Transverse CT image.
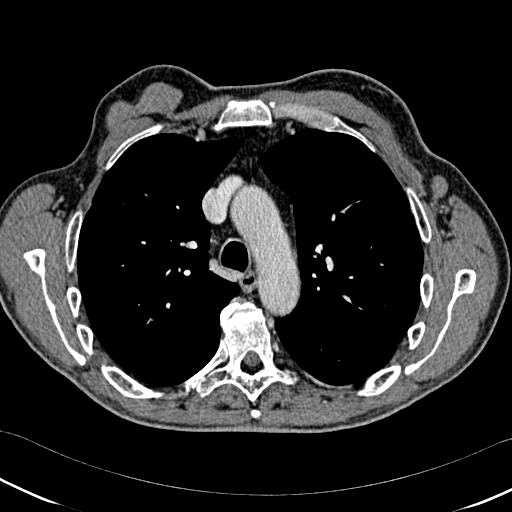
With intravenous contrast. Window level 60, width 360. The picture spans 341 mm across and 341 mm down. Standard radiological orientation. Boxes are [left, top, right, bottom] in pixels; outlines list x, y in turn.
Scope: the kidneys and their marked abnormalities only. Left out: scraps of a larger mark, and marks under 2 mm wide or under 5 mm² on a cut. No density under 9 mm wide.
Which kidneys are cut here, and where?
No kidney is on this slice, which lies roughly 17 cm above the level of the kidneys.
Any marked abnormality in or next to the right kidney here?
No.
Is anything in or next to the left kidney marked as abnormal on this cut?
No.